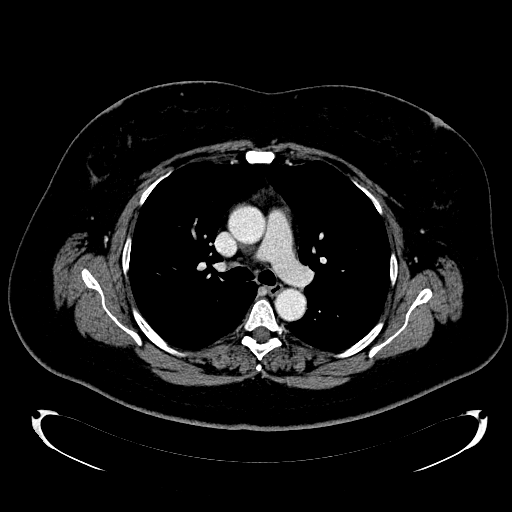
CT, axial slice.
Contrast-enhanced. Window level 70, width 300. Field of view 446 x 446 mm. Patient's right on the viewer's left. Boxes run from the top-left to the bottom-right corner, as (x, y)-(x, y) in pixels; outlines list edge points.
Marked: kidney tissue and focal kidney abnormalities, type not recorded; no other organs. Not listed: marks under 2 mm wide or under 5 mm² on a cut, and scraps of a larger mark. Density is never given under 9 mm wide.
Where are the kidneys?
The slice lies above the level of the kidneys, by about 17 cm; no kidney tissue is cut.
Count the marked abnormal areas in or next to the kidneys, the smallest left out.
None.